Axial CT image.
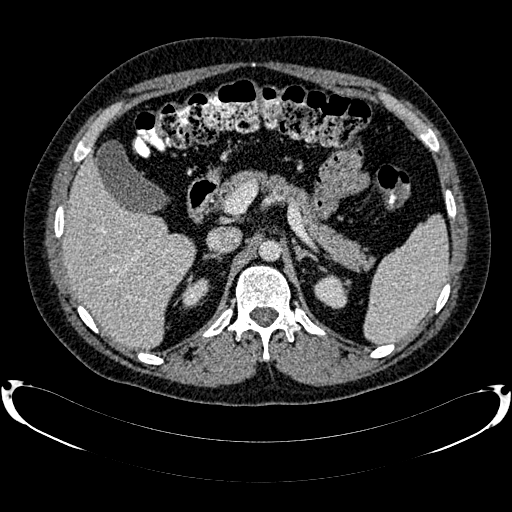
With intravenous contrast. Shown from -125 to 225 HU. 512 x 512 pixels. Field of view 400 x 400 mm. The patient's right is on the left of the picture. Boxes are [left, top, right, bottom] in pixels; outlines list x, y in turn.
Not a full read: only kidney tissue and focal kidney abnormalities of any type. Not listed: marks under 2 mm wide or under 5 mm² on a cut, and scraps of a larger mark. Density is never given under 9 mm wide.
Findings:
Right kidney [180, 277, 211, 308], at the level of its upper third. Left kidney [313, 273, 349, 310]; the slice crosses its upper third.
No focal abnormality is recorded in either kidney on this cut.